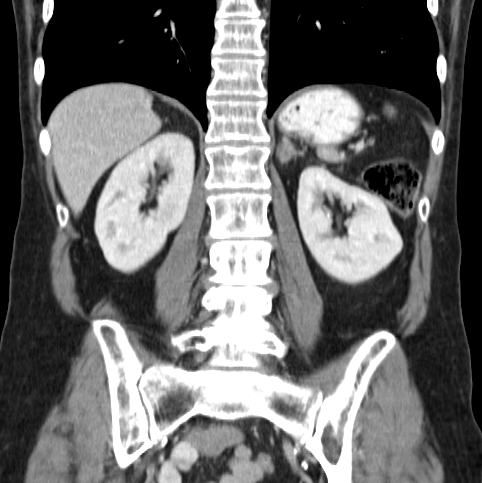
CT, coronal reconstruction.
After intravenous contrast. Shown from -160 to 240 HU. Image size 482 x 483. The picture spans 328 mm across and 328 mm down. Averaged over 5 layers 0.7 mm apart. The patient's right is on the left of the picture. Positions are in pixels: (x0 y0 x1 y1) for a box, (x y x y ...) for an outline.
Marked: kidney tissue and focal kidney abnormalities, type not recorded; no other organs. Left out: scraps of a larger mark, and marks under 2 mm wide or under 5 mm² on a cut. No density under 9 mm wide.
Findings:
Right kidney tissue: outline (166 131 174 131 182 135 186 135 195 150 195 173 192 181 192 187 186 212 178 227 174 231 168 233 168 236 165 240 162 249 156 255 143 266 131 272 124 272 113 267 108 263 99 244 98 237 95 233 94 228 97 202 102 193 104 185 119 161 146 144 153 138). Left kidney tissue: outline (311 166 322 167 349 185 353 185 357 188 370 192 377 196 386 206 397 230 402 237 403 244 401 251 373 276 358 282 347 283 340 281 326 273 311 251 306 246 298 218 298 190 299 181 302 173 306 168).
No focal abnormality is marked in either kidney on this image.